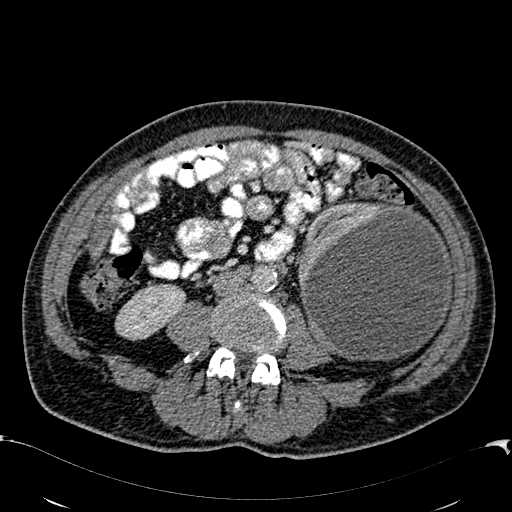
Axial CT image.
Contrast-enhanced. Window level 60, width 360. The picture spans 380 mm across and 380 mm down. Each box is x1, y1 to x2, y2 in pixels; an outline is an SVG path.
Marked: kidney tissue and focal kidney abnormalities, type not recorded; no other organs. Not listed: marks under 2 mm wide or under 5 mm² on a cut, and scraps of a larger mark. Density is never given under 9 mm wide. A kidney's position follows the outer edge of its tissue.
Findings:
Right kidney tissue: outline M162 285H173L181 288L185 294L184 303L179 307L174 316L164 326L144 339L132 340L123 338L116 330L115 326V319L121 310L138 292L145 290L149 287Z, cut through its lower pole. Left kidney tissue: outline M356 203H387L395 208L379 213L375 217L353 227L333 240L316 258L308 273L305 284L307 311L310 318L319 331L324 335L338 352L348 357L346 359L327 352L320 345L313 334L302 308L298 288V272L303 260L306 236L319 214L324 210L332 207Z.
Focal lesion of the left kidney, 118 x 106 mm, outline M393 208H401L419 216L430 223L440 235L446 249L450 265V305L439 330L433 339L421 349L413 353L389 360H356L339 354L316 328L307 312L305 283L308 272L316 257L332 240L352 227L374 217L378 213Z; attenuation near 15 HU, close to water in density, lower than the kidney tissue beside it (about 80 HU).
No focal lesion is recorded in the right kidney on this cut.